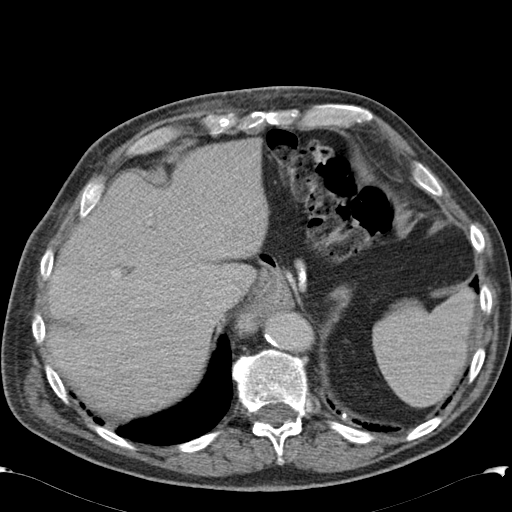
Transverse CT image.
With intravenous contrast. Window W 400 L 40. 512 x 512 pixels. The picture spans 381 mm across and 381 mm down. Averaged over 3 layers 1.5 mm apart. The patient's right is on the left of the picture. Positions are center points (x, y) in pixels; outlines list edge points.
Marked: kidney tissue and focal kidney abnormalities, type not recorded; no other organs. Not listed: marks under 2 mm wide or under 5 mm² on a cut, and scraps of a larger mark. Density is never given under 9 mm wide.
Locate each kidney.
This slice is less than 3 cm above the level of the kidneys and shows no kidney.
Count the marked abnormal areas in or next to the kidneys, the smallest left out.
None.